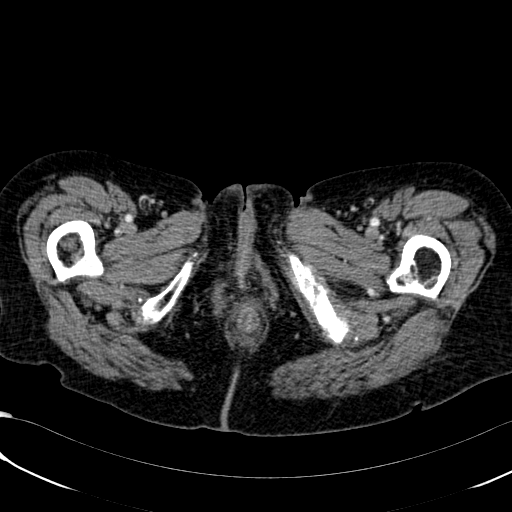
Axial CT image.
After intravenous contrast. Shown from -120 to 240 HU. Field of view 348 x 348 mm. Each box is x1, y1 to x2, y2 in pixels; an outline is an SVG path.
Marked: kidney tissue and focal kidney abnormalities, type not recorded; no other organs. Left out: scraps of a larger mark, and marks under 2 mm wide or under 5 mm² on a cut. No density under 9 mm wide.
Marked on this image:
This slice is roughly 21 cm below the level of the kidneys and shows no kidney.